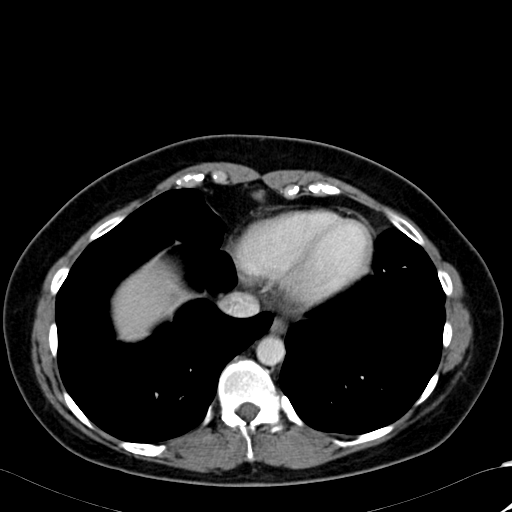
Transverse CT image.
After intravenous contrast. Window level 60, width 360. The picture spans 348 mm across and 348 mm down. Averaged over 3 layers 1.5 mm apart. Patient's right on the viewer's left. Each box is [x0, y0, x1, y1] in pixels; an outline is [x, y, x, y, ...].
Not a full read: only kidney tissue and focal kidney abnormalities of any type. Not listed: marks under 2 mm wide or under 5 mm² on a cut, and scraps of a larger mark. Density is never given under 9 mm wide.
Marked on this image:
This slice is roughly 4 cm above the level of the kidneys and shows no kidney.